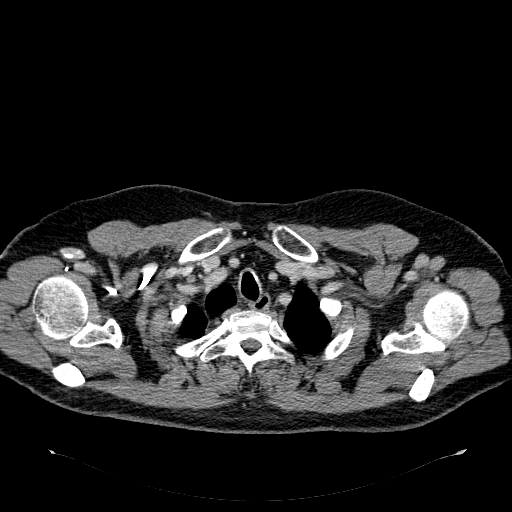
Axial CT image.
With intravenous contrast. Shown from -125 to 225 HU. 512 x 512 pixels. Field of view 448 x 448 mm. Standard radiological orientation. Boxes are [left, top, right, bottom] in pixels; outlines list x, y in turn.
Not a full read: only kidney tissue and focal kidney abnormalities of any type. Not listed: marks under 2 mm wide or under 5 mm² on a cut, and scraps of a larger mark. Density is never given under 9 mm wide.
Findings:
No kidney is on this slice, which lies about 27 cm above the level of the kidneys.